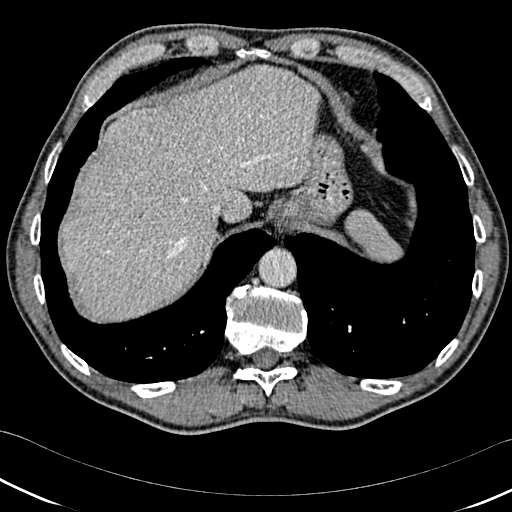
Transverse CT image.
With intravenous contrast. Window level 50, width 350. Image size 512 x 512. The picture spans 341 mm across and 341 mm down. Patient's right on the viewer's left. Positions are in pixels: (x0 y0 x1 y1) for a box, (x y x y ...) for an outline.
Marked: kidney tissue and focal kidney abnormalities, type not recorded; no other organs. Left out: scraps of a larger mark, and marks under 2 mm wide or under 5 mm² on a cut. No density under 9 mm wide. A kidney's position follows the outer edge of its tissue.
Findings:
This slice is less than 3 cm above the level of the kidneys and shows no kidney.